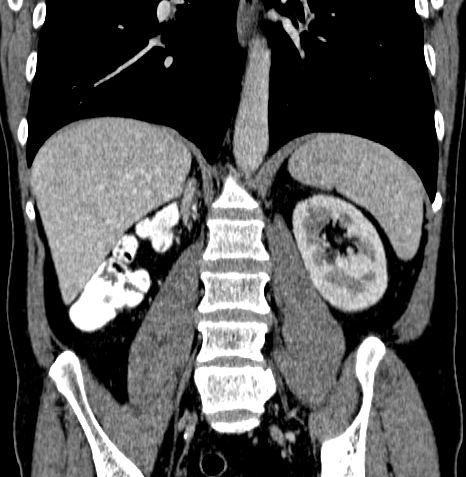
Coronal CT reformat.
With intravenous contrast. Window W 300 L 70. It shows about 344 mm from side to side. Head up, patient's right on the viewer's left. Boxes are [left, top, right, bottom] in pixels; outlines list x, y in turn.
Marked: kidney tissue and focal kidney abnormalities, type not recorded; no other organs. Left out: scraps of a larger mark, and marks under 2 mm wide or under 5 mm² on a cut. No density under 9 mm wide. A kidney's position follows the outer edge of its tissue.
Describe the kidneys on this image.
The right renal fossa holds no kidney. Left kidney tissue: [291, 193, 390, 313].
No abnormality is recorded in the left kidney on this cut.